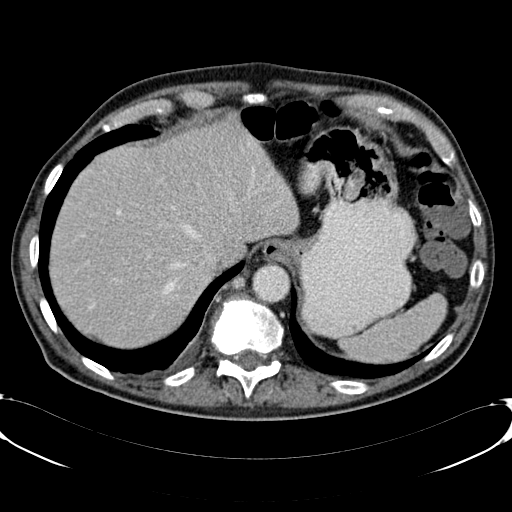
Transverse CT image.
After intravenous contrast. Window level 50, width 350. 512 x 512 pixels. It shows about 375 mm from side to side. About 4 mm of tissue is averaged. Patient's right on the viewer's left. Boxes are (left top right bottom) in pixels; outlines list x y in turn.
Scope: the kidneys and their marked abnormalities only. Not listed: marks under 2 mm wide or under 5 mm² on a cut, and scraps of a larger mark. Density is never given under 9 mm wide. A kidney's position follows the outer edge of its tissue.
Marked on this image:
No kidney is on this slice, which lies roughly 4 cm above the level of the kidneys.